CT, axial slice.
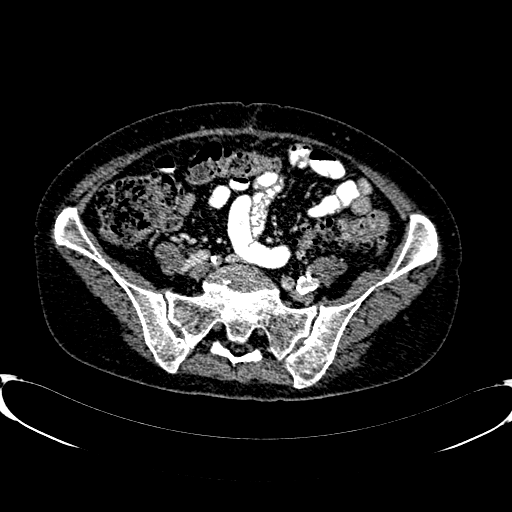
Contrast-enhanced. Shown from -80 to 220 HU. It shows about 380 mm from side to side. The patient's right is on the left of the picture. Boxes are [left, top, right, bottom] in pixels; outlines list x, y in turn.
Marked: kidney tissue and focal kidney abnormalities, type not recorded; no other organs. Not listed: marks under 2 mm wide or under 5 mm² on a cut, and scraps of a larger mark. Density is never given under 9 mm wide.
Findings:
The slice lies below the level of the kidney, by about 3 cm; no kidney tissue is cut.